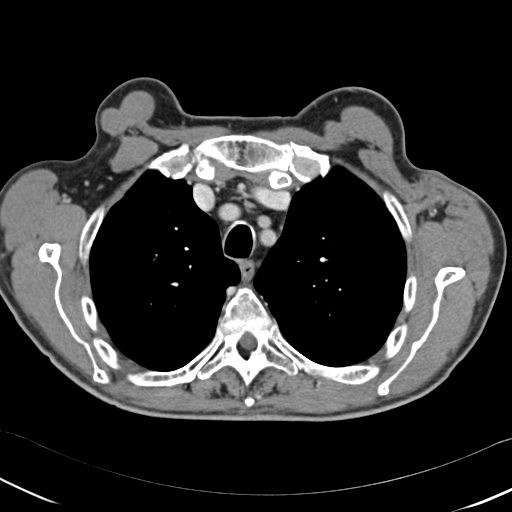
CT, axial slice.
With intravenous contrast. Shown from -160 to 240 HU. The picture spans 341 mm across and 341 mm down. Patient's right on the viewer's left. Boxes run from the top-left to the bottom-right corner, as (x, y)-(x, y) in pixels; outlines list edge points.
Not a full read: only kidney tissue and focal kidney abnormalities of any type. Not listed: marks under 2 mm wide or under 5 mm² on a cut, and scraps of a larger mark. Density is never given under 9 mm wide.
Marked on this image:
This slice is about 20 cm above the level of the kidneys and shows no kidney.